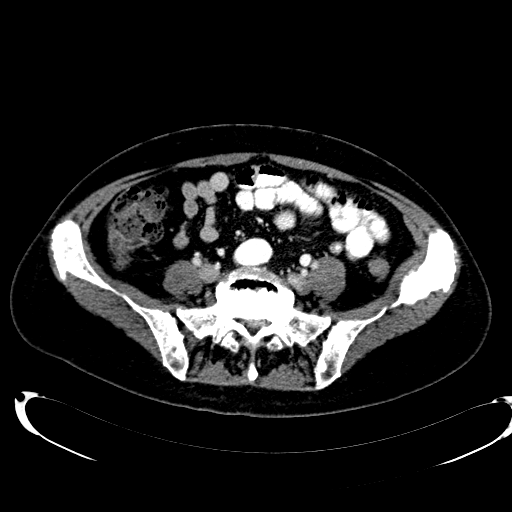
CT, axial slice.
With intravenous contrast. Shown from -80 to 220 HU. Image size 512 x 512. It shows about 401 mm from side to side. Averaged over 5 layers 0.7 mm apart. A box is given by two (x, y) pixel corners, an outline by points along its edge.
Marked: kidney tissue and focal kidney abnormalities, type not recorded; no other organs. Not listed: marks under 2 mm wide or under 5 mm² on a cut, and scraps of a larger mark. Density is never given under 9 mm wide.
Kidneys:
No kidney is on this slice, which lies less than 3 cm below the level of the kidneys.